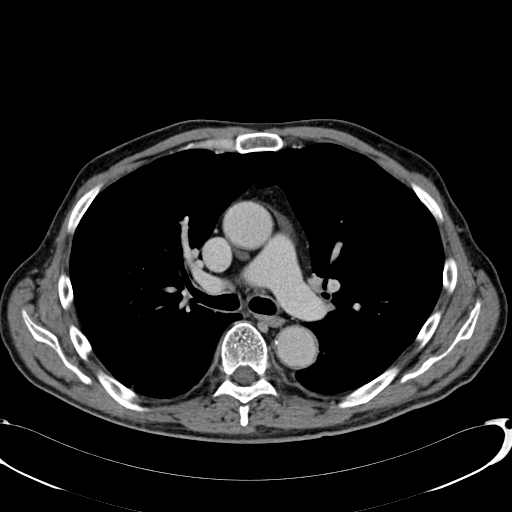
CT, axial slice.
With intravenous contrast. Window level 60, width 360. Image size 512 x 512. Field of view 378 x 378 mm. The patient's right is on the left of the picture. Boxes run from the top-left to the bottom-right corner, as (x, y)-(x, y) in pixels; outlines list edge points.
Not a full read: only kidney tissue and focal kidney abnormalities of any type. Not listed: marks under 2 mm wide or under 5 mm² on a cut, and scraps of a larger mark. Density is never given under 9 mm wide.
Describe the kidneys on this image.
The slice lies above the level of the kidneys, by roughly 18 cm; no kidney tissue is cut.